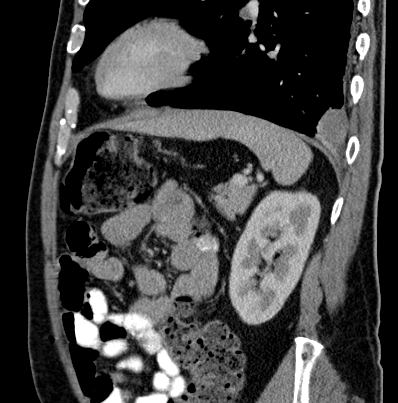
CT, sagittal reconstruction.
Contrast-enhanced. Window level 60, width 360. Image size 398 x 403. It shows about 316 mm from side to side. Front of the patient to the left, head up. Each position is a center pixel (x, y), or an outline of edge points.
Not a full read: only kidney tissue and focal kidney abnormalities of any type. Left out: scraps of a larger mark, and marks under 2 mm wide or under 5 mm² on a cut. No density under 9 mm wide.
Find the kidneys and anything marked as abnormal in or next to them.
Left kidney tissue: outline (273, 192) (306, 192) (318, 200) (321, 208) (321, 214) (308, 259) (293, 292) (273, 318) (261, 324) (249, 325) (246, 324) (237, 313) (229, 294) (229, 275) (232, 266) (232, 257) (238, 240) (245, 230) (247, 222) (252, 216) (256, 207) (264, 198).
No focal lesion is recorded in the left kidney on this cut.